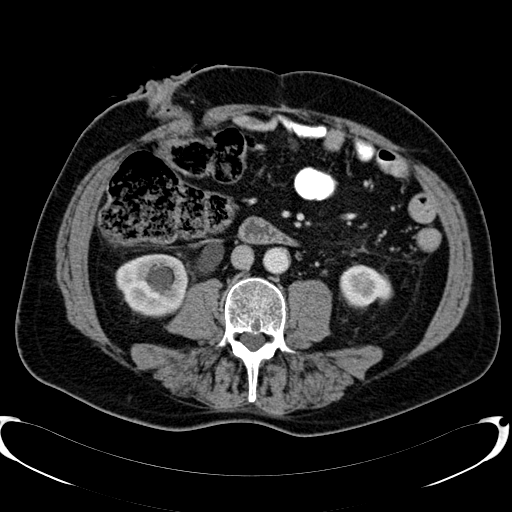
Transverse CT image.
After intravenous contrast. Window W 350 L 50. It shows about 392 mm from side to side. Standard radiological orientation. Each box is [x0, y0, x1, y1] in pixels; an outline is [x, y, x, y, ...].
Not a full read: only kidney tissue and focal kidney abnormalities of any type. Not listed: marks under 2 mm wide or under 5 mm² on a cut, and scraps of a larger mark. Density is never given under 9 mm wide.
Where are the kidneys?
The right renal parenchyma is at [114, 252, 190, 318]. The left renal parenchyma is at [339, 263, 394, 309], at the level of its lower third.
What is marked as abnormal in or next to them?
No focal abnormality is marked in either kidney on this image.